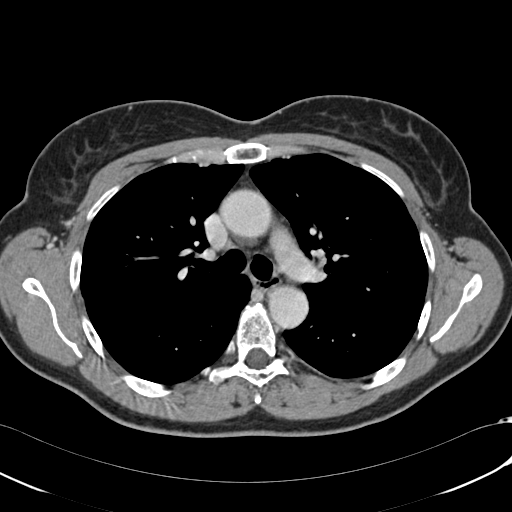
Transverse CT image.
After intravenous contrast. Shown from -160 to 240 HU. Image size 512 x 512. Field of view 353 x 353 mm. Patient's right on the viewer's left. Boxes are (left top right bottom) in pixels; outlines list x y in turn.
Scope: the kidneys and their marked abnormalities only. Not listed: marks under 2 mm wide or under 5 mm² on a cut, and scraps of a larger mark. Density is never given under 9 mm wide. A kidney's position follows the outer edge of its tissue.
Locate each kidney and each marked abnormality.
No kidney is on this slice, which lies about 17 cm above the level of the kidneys.